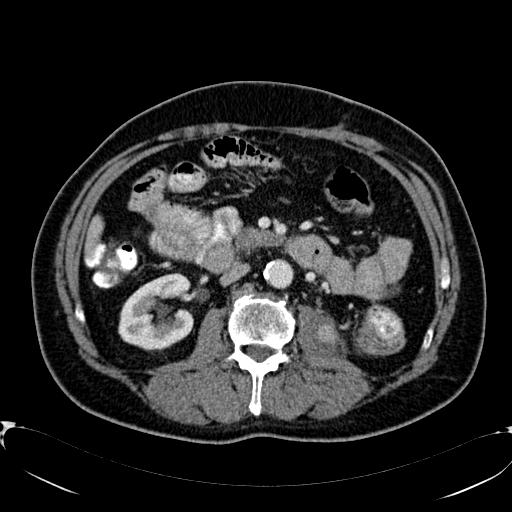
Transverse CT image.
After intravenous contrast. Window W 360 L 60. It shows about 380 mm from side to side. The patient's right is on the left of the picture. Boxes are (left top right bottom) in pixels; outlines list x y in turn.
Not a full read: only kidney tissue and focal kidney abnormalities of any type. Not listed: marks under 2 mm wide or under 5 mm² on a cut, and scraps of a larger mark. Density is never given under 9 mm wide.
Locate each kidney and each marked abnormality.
Right kidney tissue: outline (172 274 182 274 186 277 190 283 190 288 185 292 185 295 182 293 178 296 156 296 156 298 154 299 155 303 148 312 148 314 152 321 151 323 154 326 157 327 158 325 171 323 176 319 179 311 186 311 193 318 191 331 184 338 164 348 150 349 143 347 141 345 134 345 130 342 125 341 121 337 119 332 119 325 124 306 139 289 155 280 162 278 163 276 168 276). There is no left kidney.
The right kidney shows no marked focal abnormality here.